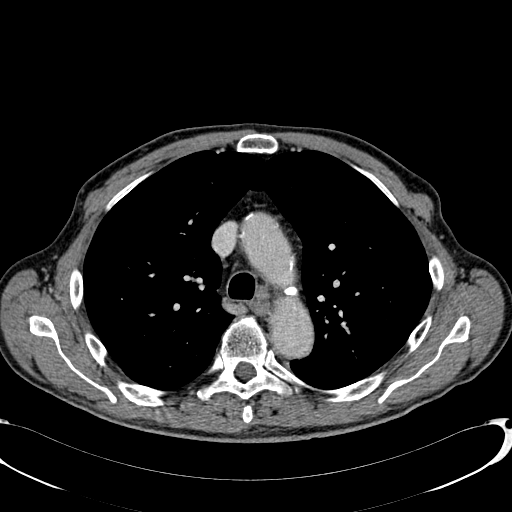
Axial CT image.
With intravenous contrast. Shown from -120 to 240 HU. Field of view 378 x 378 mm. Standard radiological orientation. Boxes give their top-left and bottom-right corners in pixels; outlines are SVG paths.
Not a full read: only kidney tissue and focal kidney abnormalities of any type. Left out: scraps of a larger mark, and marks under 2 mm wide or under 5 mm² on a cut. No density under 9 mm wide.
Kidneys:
No kidney is on this slice, which lies about 21 cm above the level of the kidneys.